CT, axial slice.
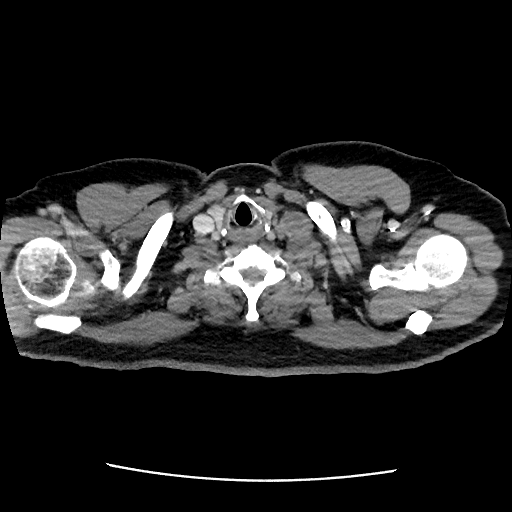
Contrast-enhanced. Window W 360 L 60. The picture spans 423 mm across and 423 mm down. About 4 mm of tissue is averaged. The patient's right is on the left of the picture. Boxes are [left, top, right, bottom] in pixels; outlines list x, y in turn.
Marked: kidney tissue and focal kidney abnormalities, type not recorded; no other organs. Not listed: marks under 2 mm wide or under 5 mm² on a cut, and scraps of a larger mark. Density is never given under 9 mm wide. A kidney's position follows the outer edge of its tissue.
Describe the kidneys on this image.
This slice is roughly 29 cm above the level of the kidneys and shows no kidney.